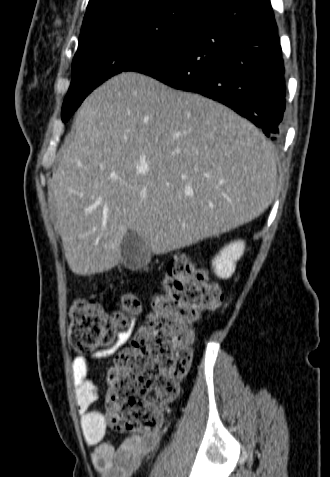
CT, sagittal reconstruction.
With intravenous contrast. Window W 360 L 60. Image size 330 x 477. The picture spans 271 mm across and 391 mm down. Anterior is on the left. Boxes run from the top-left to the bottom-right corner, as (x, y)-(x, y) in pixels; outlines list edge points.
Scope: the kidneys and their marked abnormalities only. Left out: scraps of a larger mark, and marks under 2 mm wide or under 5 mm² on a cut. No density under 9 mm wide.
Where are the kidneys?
Right kidney (211, 238)-(246, 280).
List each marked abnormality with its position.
No focal abnormality is marked in the right kidney on this image.